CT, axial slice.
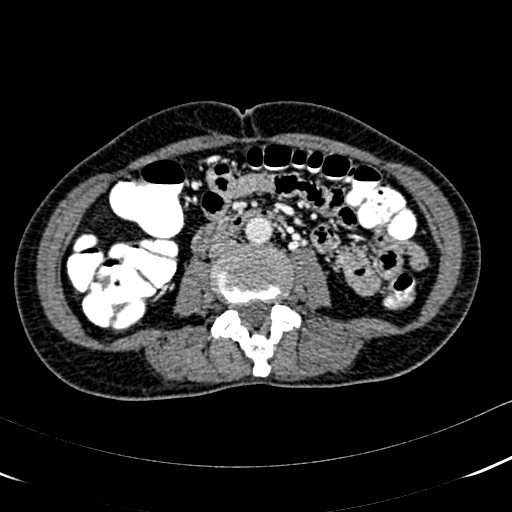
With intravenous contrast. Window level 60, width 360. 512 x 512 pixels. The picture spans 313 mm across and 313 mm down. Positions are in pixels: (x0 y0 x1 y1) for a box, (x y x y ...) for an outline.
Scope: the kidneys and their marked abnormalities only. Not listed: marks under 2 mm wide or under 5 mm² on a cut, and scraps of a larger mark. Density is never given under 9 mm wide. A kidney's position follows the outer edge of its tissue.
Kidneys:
This slice is less than 3 cm below the level of the kidneys and shows no kidney.